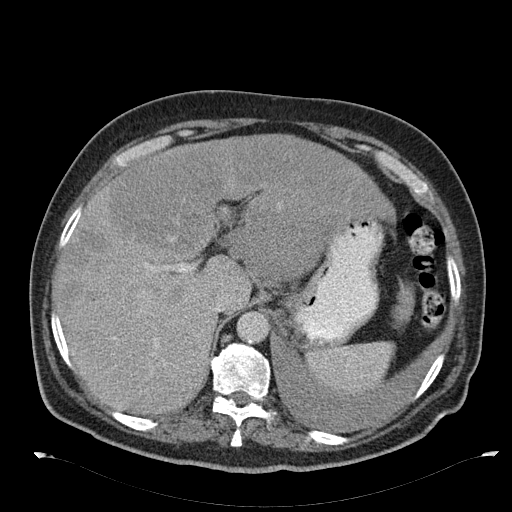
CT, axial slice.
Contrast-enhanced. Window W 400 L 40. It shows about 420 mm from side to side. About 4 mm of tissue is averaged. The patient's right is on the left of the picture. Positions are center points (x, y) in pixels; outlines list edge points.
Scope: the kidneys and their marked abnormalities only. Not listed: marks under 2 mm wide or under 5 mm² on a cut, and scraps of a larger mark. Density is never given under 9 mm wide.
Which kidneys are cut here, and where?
This slice is roughly 3 cm above the level of the kidneys and shows no kidney.
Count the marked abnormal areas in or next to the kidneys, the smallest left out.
None.